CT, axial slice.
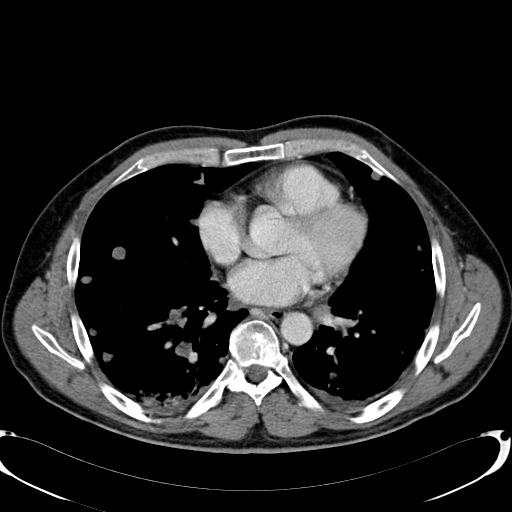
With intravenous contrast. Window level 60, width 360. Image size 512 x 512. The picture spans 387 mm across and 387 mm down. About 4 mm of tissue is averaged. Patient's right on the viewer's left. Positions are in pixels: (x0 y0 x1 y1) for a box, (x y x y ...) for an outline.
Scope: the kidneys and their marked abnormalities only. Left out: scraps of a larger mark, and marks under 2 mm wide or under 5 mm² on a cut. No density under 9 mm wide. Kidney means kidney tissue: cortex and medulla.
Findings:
This slice is about 10 cm above the level of the kidney and shows no kidney.